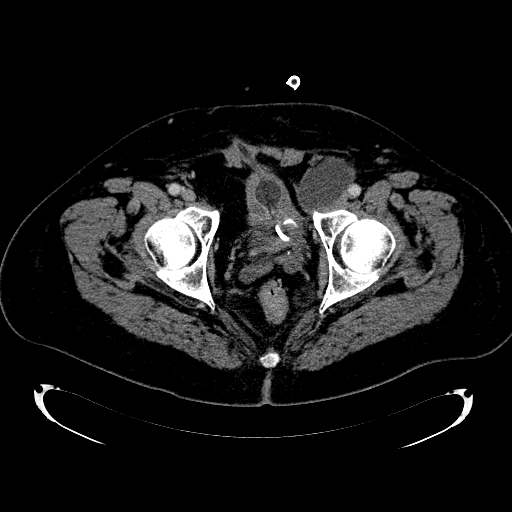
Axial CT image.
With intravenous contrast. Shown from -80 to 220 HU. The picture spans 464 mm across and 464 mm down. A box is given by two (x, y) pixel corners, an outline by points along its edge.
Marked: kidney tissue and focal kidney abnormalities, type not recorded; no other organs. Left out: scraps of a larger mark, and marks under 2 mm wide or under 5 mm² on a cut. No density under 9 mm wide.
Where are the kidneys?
This slice is roughly 18 cm below the level of the kidneys and shows no kidney.
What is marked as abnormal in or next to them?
None.